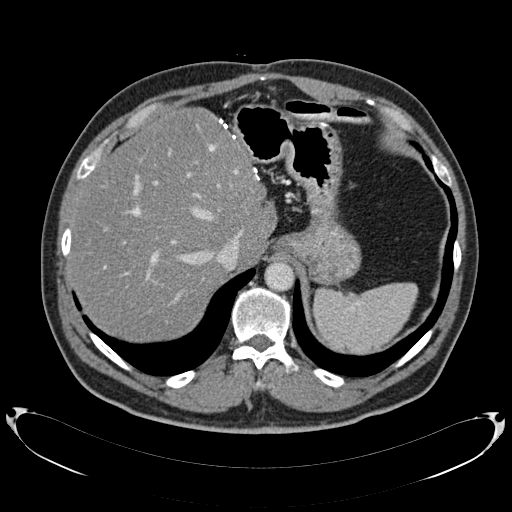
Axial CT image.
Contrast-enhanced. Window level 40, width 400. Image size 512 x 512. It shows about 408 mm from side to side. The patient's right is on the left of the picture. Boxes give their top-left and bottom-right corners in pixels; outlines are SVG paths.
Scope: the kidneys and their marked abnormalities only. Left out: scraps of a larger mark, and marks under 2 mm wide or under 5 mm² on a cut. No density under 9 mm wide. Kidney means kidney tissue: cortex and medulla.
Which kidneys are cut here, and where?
The slice lies above the level of the kidneys, by about 6 cm; no kidney tissue is cut.
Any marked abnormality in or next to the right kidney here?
No.
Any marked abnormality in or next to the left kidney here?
No.